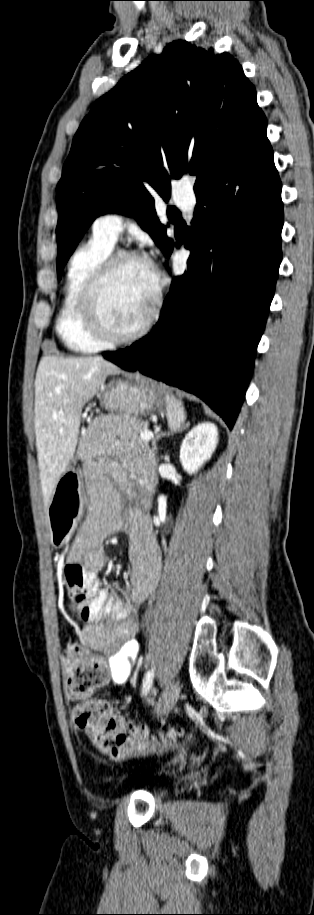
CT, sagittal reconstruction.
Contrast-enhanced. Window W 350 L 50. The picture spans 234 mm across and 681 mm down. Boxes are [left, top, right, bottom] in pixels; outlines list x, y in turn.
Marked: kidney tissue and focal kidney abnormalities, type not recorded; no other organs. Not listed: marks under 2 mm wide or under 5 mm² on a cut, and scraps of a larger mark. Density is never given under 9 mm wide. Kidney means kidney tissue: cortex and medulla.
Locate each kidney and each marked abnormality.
Left kidney tissue: [178, 419, 220, 476].
The left kidney shows no marked lesion here.